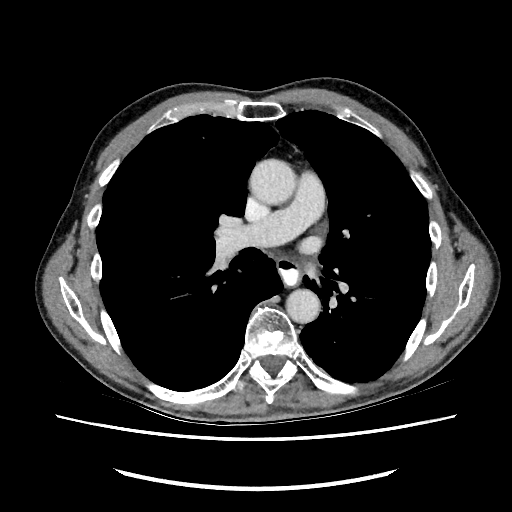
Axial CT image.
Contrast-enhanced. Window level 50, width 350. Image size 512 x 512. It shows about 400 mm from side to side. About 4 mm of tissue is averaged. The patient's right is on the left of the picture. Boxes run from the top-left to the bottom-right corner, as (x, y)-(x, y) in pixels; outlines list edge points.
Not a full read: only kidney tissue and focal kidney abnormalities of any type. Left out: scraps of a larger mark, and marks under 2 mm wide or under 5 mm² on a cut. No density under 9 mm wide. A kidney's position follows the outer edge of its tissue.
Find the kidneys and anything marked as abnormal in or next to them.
No kidney is on this slice, which lies roughly 14 cm above the level of the kidneys.